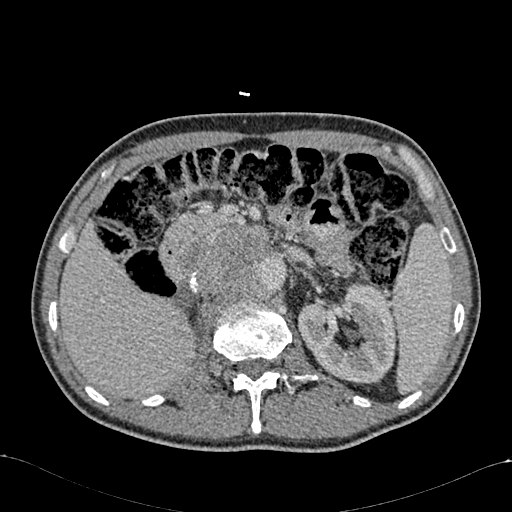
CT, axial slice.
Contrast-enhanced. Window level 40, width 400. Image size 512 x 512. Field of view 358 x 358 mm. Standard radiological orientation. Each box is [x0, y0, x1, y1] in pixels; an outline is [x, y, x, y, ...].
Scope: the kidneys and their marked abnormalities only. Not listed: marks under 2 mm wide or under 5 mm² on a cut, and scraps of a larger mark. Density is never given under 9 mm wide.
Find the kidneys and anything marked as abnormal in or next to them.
The right renal fossa holds no kidney. Left kidney [296, 283, 398, 385].
No focal abnormality is marked in the left kidney on this image.